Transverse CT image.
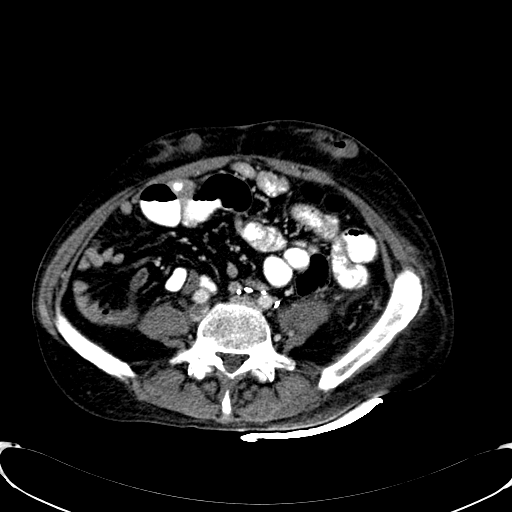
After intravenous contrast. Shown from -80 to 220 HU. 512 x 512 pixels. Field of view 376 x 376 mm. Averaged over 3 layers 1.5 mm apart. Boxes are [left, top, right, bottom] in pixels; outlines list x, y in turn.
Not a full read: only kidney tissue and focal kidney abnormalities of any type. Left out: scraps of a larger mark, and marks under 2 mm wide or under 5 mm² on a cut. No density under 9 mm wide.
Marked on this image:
The slice lies below the level of the kidneys, by roughly 4 cm; no kidney tissue is cut.